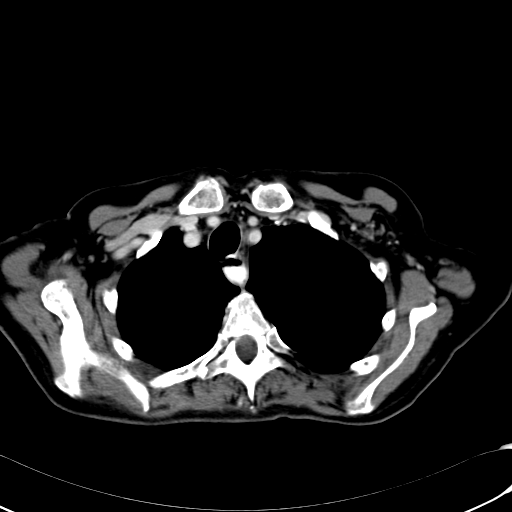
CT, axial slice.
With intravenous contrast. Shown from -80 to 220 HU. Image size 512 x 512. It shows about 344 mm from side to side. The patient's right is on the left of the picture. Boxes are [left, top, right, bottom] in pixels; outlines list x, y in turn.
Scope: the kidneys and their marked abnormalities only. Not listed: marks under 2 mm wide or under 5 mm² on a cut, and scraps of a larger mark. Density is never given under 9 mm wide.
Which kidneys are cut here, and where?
No kidney is on this slice, which lies about 20 cm above the level of the kidneys.
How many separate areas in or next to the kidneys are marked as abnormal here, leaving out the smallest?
None.